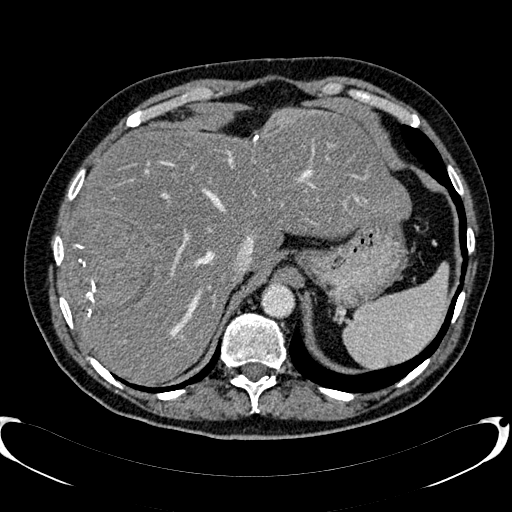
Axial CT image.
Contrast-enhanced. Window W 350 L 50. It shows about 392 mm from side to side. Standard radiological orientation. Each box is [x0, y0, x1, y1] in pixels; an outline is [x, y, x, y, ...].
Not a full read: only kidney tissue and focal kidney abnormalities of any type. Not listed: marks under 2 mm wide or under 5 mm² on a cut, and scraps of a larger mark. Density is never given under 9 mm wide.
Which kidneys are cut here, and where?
This slice is roughly 3 cm above the level of the kidneys and shows no kidney.
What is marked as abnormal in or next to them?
None.